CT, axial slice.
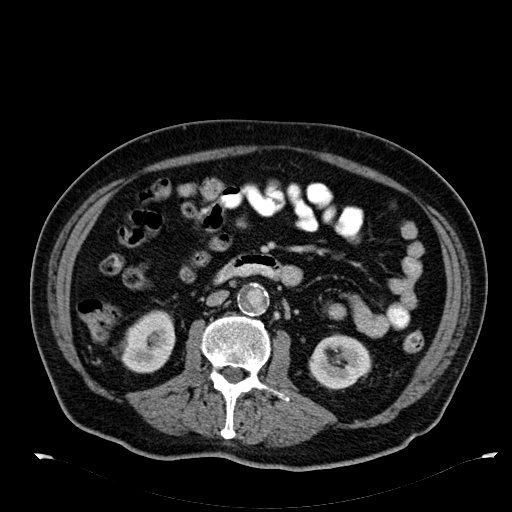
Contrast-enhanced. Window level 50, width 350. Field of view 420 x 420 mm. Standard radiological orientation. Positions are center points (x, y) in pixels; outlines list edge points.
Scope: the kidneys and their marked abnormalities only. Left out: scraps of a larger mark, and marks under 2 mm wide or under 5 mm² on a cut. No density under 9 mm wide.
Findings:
Right kidney tissue: outline (152, 311) (163, 311) (171, 316) (173, 319) (176, 341) (174, 342) (171, 355) (162, 367) (154, 372) (134, 372) (132, 369) (127, 367) (122, 360) (123, 352) (121, 349) (121, 344) (124, 338) (126, 337) (128, 329) (132, 327) (141, 317) (147, 315); the slice crosses its lower pole. Left kidney tissue: outline (338, 334) (349, 336) (350, 338) (360, 341) (366, 347) (369, 352) (369, 355) (372, 358) (372, 369) (371, 372) (359, 379) (354, 385) (348, 386) (344, 389) (330, 389) (319, 383) (313, 377) (310, 369) (310, 361) (317, 345) (323, 339), cut through its lower pole.
The right kidney shows no marked focal abnormality here.